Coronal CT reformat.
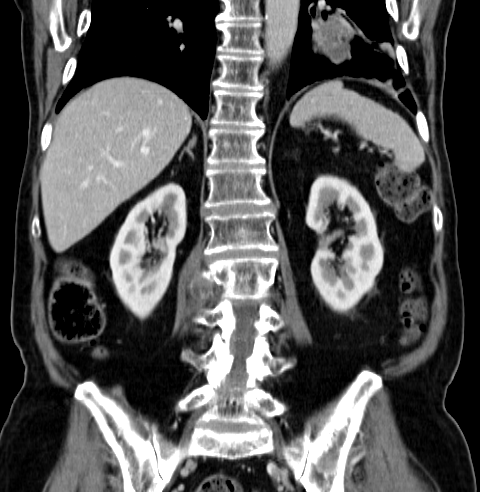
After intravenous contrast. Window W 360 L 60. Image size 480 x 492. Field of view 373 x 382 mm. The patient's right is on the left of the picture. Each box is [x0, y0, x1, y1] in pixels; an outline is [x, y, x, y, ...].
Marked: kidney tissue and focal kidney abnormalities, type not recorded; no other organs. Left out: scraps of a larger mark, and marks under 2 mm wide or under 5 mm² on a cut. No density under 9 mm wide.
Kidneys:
Right kidney tissue: outline [170, 183, 177, 183, 183, 189, 186, 202, 187, 228, 184, 237, 176, 251, 172, 278, 166, 292, 155, 309, 147, 317, 140, 318, 128, 310, 126, 304, 121, 299, 116, 289, 113, 281, 113, 273, 110, 266, 110, 252, 115, 242, 115, 237, 130, 211, 156, 189]. Left kidney tissue: outline [323, 175, 333, 175, 346, 179, 359, 190, 368, 203, 373, 214, 374, 220, 377, 225, 379, 241, 383, 250, 382, 268, 376, 277, 372, 288, 353, 307, 346, 311, 337, 311, 327, 304, 317, 290, 311, 273, 311, 263, 318, 247, 322, 243, 322, 240, 328, 237, 332, 237, 335, 233, 340, 234, 333, 242, 330, 243, 328, 246, 335, 255, 335, 259, 332, 263, 332, 266, 335, 269, 337, 269, 341, 266, 344, 263, 342, 254, 349, 242, 348, 238, 355, 230, 354, 222, 350, 210, 343, 203, 337, 202, 333, 202, 326, 207, 326, 212, 323, 218, 324, 228, 321, 230, 315, 230, 310, 228, 306, 224, 306, 212, 308, 208, 310, 188, 314, 180].